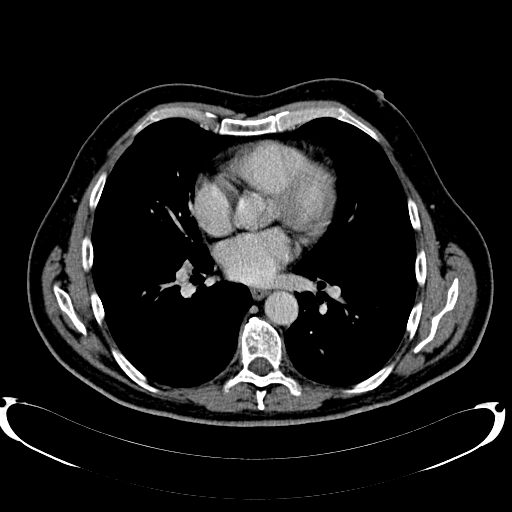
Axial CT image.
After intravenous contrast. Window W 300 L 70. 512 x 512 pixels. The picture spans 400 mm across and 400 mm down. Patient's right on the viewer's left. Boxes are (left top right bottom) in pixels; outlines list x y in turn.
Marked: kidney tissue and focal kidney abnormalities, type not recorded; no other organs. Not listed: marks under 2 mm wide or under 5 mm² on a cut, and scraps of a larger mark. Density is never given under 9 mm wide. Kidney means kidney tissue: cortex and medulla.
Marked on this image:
The slice lies above the level of the kidneys, by about 10 cm; no kidney tissue is cut.